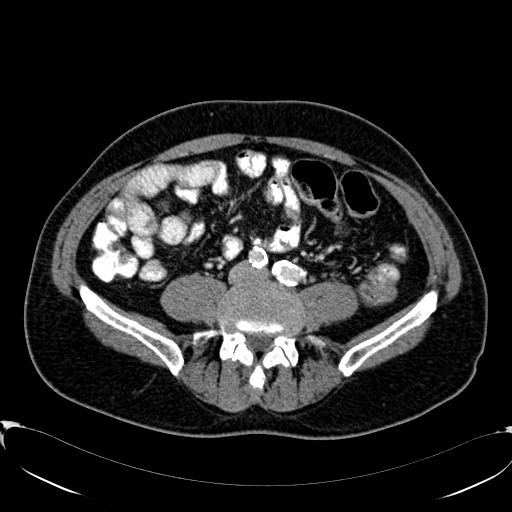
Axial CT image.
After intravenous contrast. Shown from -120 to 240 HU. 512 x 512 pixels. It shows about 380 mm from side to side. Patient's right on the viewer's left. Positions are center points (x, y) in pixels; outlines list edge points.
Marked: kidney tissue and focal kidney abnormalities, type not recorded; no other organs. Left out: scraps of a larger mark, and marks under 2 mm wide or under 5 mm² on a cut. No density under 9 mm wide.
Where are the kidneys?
No kidney is on this slice, which lies about 4 cm below the level of the kidney.
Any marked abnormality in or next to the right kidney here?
No.
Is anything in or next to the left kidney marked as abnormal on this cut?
No.